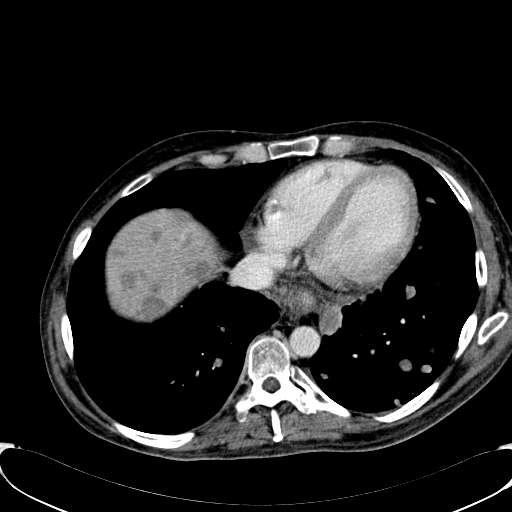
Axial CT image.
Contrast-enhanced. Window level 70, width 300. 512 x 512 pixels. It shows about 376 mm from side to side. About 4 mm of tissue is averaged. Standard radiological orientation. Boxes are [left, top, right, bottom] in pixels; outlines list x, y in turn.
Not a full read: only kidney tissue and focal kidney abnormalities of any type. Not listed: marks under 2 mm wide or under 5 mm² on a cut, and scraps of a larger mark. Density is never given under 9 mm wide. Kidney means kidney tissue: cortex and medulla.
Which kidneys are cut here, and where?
The slice lies above the level of the kidneys, by roughly 9 cm; no kidney tissue is cut.
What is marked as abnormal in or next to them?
None.